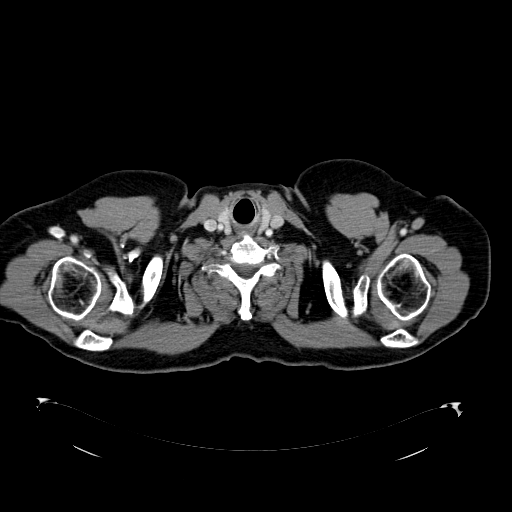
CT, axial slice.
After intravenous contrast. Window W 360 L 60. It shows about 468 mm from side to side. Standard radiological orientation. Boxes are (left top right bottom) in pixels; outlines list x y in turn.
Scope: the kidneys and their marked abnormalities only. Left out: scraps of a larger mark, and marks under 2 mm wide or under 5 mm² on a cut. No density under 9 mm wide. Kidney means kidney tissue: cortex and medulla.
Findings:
This slice is about 29 cm above the level of the kidneys and shows no kidney.